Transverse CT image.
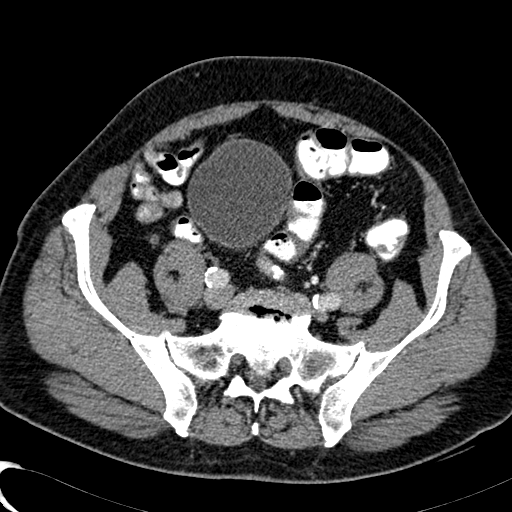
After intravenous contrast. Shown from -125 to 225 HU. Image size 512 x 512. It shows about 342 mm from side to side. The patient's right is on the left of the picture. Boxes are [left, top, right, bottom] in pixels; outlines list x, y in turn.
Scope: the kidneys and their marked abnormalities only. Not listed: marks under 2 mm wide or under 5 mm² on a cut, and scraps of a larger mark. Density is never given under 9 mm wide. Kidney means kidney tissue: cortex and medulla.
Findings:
This slice is about 6 cm below the level of the kidneys and shows no kidney.